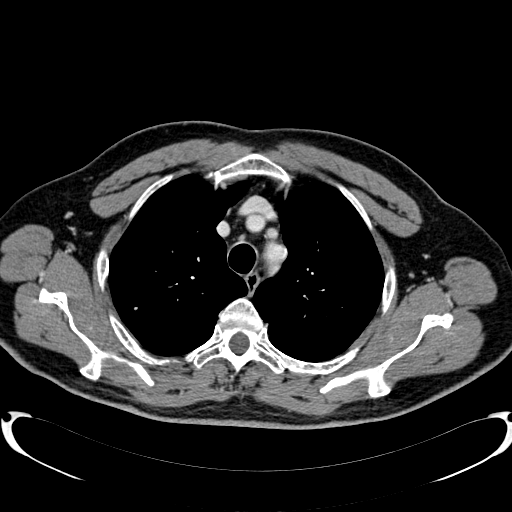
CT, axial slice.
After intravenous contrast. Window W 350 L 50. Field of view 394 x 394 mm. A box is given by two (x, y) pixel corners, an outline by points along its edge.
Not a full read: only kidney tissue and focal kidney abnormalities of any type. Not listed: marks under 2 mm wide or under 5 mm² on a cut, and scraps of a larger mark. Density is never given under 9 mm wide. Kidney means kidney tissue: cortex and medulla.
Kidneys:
This slice is roughly 21 cm above the level of the kidneys and shows no kidney.